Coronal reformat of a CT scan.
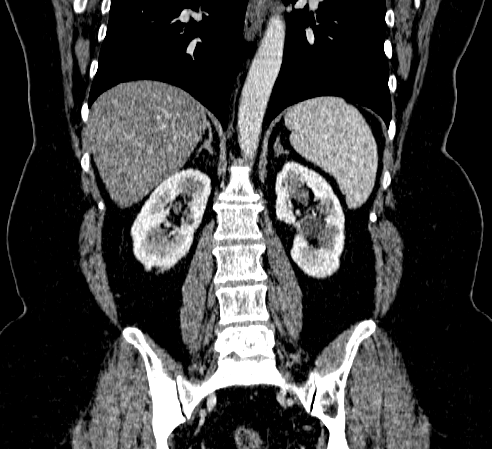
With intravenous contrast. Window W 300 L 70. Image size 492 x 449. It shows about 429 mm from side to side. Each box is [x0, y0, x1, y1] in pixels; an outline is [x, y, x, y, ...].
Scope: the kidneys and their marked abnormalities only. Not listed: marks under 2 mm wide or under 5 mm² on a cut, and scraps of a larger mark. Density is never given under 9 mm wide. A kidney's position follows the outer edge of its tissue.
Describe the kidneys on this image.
Right kidney [129, 167, 213, 272]. Left kidney tissue: outline [290, 160, 294, 160, 299, 164, 308, 167, 318, 174, 320, 174, 334, 191, 338, 198, 339, 204, 343, 210, 345, 237, 343, 250, 339, 258, 337, 269, 331, 274, 324, 277, 313, 277, 310, 274, 307, 274, 299, 267, 296, 261, 293, 260, 290, 254, 293, 245, 293, 240, 298, 231, 303, 233, 306, 240, 315, 248, 317, 247, 319, 243, 319, 238, 324, 233, 323, 231, 325, 229, 323, 226, 326, 224, 326, 217, 317, 208, 317, 203, 315, 201, 313, 193, 305, 185, 303, 187, 305, 191, 301, 194, 300, 198, 293, 199, 291, 203, 293, 210, 296, 214, 296, 224, 287, 224, 283, 222, 277, 217, 276, 214, 277, 196, 275, 186, 277, 182, 277, 176, 286, 162].
Focal lesion of the right kidney, medial part, 0.8 x 0.7 cm, at [185, 216, 196, 227]. Area marked in the left renal sinus, outline [303, 217, 321, 217, 322, 219, 321, 220, 323, 222, 319, 225, 320, 227, 316, 228, 318, 231, 317, 231, 321, 233, 320, 236, 306, 236, 299, 231, 300, 227, 305, 226, 300, 221, 303, 219]; lesion or part of the collecting system, not told apart; attenuation near 20 HU, lower than the kidney tissue beside it (about 85 HU). The left kidney has a focal lesion of 0.6 x 0.4 cm, lateral part, at [328, 201, 336, 209].